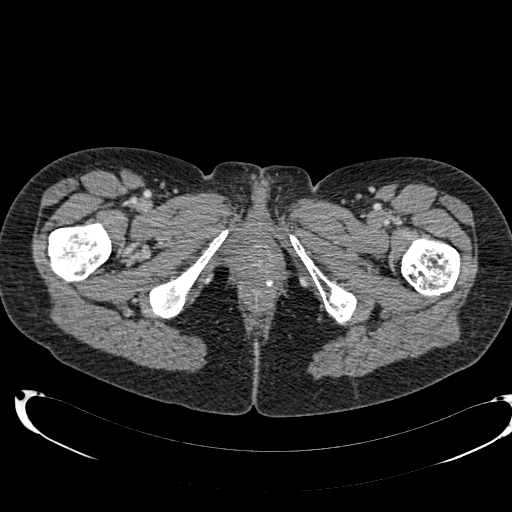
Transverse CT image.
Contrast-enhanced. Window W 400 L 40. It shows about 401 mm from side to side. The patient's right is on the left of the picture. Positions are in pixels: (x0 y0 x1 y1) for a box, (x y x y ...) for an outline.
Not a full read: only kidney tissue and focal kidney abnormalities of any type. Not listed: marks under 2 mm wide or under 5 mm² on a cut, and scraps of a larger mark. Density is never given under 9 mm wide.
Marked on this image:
No kidney is on this slice, which lies about 19 cm below the level of the kidneys.